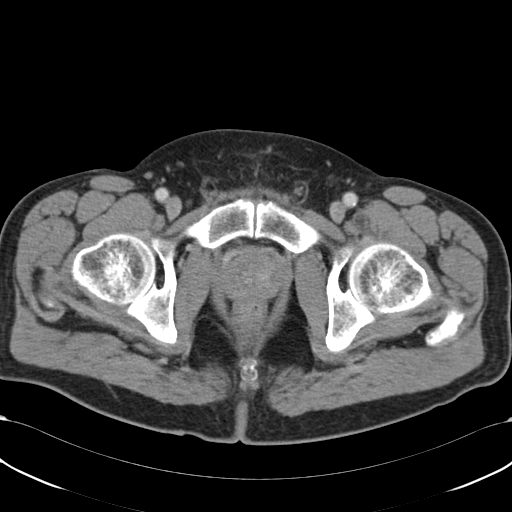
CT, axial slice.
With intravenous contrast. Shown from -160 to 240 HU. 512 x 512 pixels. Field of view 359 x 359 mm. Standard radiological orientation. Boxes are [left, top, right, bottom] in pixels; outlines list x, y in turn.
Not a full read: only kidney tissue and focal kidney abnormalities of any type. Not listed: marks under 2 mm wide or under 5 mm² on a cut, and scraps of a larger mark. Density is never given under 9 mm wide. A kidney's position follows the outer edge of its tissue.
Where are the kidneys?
The slice lies below the level of the kidneys, by roughly 17 cm; no kidney tissue is cut.
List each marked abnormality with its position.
None.